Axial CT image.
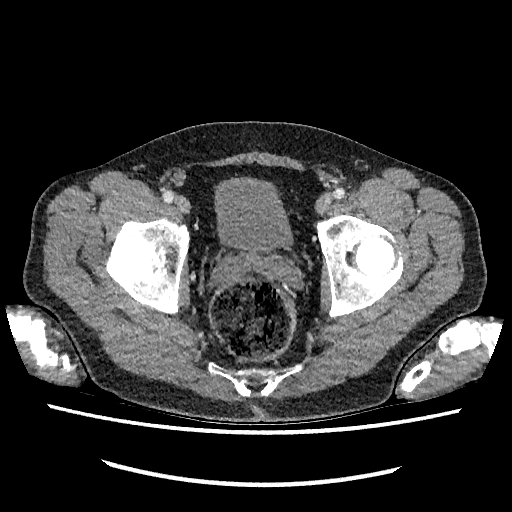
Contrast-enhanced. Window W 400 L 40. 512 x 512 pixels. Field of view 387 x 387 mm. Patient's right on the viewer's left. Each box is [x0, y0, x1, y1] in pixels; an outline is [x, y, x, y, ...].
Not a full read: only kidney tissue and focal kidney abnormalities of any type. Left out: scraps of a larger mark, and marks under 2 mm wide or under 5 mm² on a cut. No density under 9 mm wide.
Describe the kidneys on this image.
No kidney is on this slice, which lies about 16 cm below the level of the kidney.